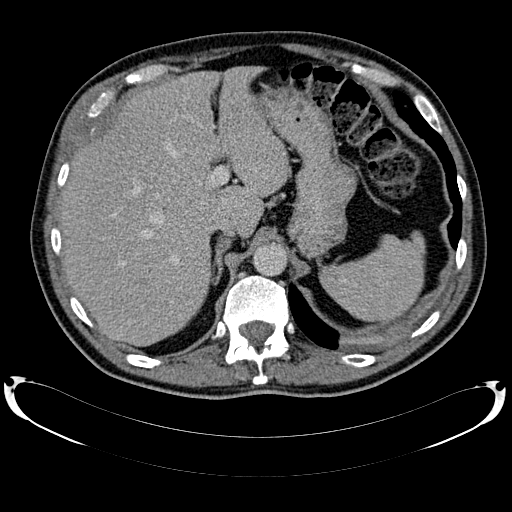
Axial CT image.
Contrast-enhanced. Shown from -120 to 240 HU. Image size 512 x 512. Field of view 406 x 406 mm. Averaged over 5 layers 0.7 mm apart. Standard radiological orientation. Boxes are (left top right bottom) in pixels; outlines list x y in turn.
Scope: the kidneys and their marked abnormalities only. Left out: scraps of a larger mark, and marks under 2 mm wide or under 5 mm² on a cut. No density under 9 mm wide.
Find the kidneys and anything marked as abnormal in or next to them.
No kidney is on this slice, which lies less than 3 cm above the level of the kidneys.